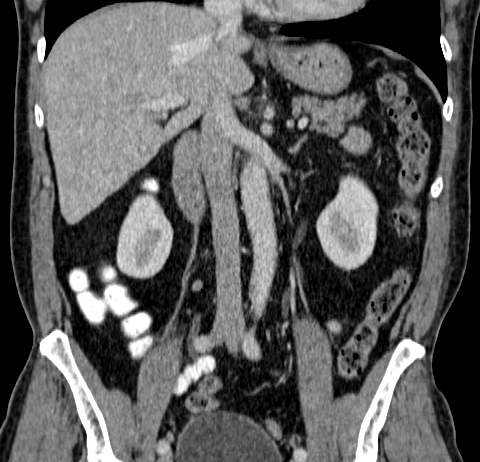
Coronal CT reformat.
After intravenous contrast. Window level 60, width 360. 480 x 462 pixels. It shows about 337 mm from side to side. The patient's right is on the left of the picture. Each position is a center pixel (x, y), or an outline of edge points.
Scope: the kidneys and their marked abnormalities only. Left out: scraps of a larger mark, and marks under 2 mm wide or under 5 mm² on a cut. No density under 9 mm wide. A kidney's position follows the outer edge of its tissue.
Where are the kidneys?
Right kidney tissue: outline (141, 197) (152, 197) (158, 207) (162, 210) (162, 212) (168, 219) (172, 227) (171, 252) (165, 262) (165, 265) (153, 278) (131, 278) (127, 274) (124, 274) (118, 265) (118, 246) (123, 223) (131, 212) (135, 203). Left kidney tissue: outline (345, 178) (353, 178) (355, 180) (359, 180) (365, 188) (368, 188) (370, 190) (377, 205) (376, 241) (374, 243) (373, 252) (363, 265) (361, 265) (355, 270) (344, 270) (335, 265) (326, 255) (320, 243) (319, 237) (317, 235) (317, 219) (326, 206) (336, 196) (340, 189) (342, 180).
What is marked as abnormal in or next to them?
No focal abnormality is marked in either kidney on this image.